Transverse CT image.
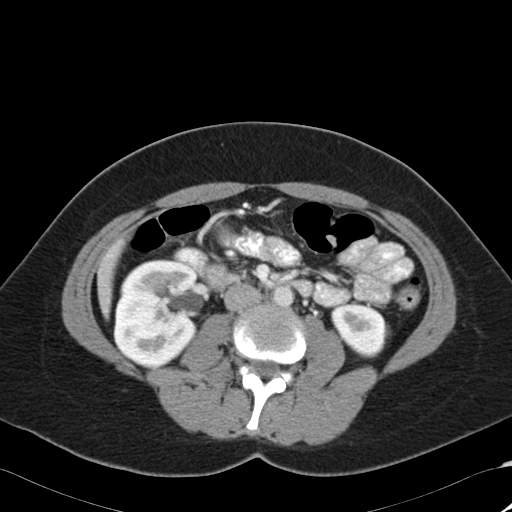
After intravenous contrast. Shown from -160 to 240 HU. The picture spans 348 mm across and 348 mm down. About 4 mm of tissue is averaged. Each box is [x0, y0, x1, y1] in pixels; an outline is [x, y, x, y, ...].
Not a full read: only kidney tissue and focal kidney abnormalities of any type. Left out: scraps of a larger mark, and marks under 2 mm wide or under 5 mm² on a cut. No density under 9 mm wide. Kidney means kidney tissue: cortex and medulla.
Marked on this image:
Right kidney [112, 259, 198, 369], at the level of its interpolar region. Left kidney [330, 303, 387, 358]; the slice crosses its lower pole.
No focal abnormality is marked in either kidney on this image.